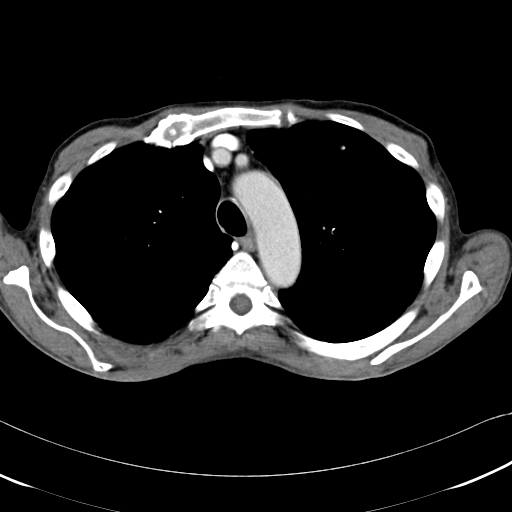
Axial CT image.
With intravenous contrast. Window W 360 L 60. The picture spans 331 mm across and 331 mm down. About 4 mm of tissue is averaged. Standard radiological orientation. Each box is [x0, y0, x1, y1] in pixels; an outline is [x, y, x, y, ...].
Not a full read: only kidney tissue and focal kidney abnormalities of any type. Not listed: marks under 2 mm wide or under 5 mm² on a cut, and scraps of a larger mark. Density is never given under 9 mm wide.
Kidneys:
No kidney is on this slice, which lies roughly 17 cm above the level of the kidneys.